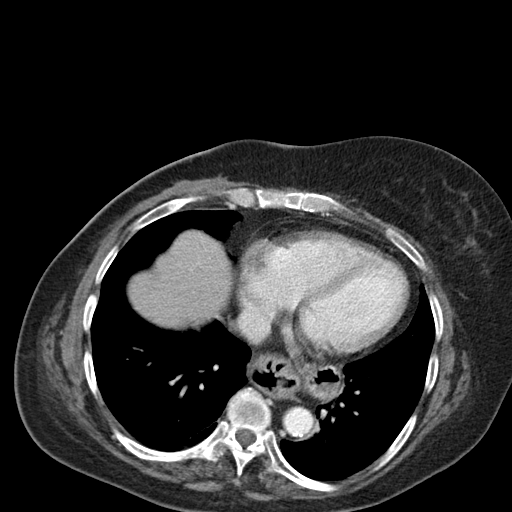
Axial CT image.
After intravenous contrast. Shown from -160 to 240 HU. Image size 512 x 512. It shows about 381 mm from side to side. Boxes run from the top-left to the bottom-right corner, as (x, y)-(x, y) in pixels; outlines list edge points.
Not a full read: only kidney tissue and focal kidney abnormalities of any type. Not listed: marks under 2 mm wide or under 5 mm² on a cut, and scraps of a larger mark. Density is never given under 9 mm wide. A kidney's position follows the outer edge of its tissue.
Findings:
This slice is roughly 6 cm above the level of the kidneys and shows no kidney.